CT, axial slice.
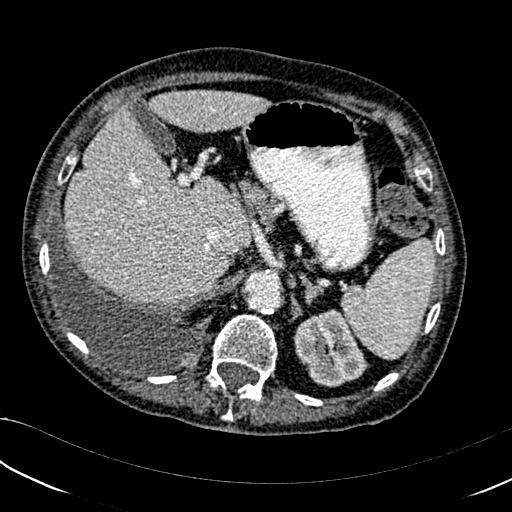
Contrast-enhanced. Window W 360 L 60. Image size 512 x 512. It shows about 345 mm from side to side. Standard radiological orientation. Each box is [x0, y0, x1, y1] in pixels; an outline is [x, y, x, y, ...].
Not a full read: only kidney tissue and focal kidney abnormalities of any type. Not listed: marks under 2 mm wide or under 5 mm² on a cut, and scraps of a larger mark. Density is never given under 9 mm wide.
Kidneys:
No right kidney on this image. The left renal parenchyma is at [293, 310, 369, 388]; the slice crosses its upper pole.
[{"finding": "abnormality", "kidney": "left", "site": "lateral part", "size": "10 by 9 mm", "density": "about 20 HU inside, darker than the nearby kidney tissue (about 120 HU)", "location": "[335, 340, 351, 356]"}]